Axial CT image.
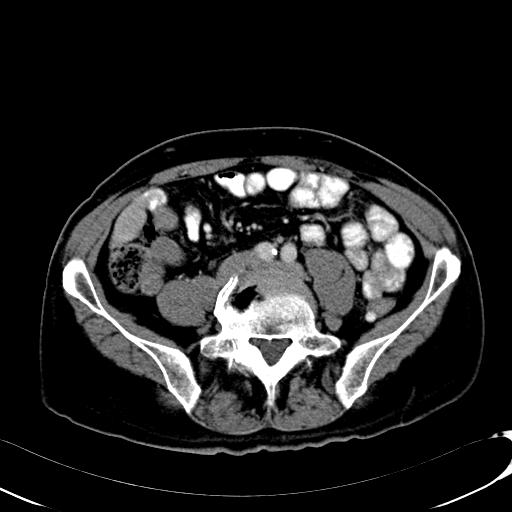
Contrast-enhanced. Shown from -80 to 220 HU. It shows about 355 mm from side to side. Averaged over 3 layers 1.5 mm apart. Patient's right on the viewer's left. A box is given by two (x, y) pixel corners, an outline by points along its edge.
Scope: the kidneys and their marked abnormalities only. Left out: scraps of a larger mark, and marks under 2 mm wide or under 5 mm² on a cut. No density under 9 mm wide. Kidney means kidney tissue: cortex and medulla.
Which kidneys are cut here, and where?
No kidney is on this slice, which lies about 4 cm below the level of the kidneys.
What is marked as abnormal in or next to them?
None.